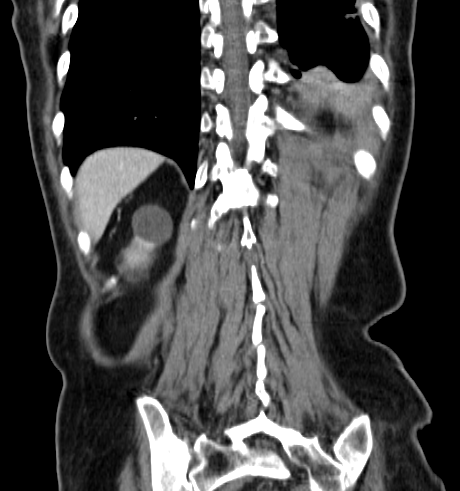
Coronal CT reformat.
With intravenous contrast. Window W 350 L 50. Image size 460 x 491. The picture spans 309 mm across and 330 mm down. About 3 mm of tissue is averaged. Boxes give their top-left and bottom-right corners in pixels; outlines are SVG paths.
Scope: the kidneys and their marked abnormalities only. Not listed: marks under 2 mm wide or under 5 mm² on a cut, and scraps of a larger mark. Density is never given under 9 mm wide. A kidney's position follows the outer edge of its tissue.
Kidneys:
Right kidney x1=123 y1=232 x2=155 y2=271. The left kidney is not seen on this cut.
Lesion of the right kidney, upper pole, 31 x 26 mm, at x1=131 y1=204 x2=175 y2=246; mean about 10 HU, near water density, lower than the kidney tissue beside it (about 80 HU).